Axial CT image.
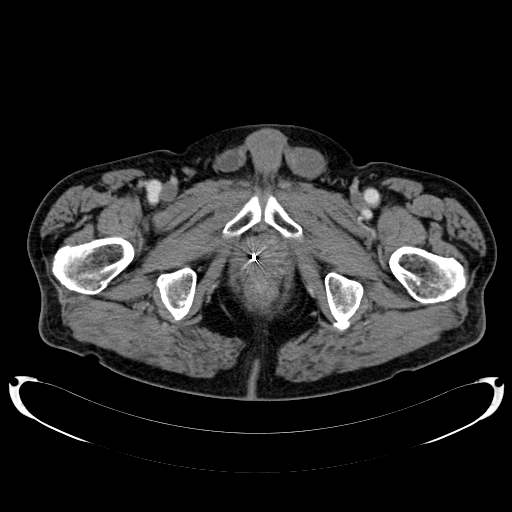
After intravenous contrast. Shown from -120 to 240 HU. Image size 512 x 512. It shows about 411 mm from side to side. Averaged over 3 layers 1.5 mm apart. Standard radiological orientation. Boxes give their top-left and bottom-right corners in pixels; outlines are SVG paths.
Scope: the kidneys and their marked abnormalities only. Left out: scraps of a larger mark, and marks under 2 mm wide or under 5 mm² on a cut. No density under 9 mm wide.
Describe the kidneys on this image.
The slice lies below the level of the kidneys, by about 19 cm; no kidney tissue is cut.